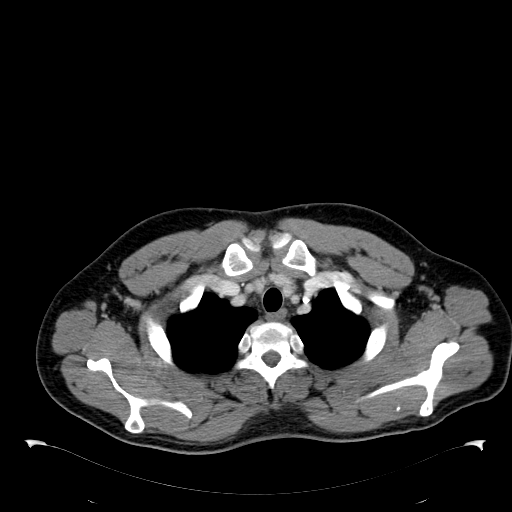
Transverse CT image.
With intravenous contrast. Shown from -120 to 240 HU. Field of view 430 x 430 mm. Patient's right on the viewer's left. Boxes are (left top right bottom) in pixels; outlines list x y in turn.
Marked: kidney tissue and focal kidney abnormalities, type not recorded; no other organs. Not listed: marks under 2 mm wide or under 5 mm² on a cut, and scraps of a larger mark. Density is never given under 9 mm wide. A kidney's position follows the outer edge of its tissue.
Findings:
The slice lies above the level of the kidneys, by about 24 cm; no kidney tissue is cut.